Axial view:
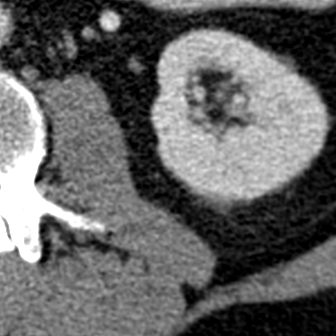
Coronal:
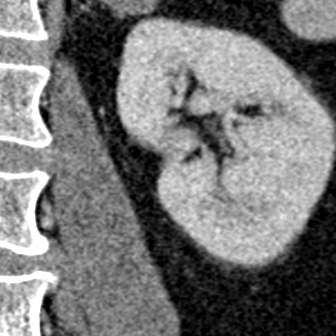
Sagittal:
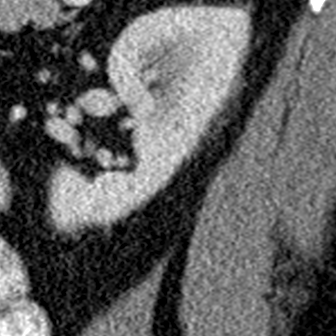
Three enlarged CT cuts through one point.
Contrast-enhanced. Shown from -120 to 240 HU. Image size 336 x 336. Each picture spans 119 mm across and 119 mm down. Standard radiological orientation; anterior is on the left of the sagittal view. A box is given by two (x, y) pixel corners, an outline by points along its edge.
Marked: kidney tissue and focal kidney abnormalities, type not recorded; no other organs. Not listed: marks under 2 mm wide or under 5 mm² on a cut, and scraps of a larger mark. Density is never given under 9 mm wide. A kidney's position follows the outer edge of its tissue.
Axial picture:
Left kidney tissue: (150, 27)-(330, 203).
The left kidney shows no marked abnormality here.
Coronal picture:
Left kidney tissue: (116, 16)-(335, 270).
No focal abnormality is marked in the left kidney on this image.
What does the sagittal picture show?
Left kidney tissue: (49, 1)-(252, 233).
No abnormality is recorded in the left kidney on this cut.